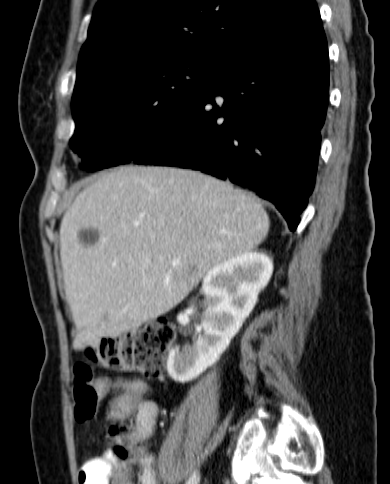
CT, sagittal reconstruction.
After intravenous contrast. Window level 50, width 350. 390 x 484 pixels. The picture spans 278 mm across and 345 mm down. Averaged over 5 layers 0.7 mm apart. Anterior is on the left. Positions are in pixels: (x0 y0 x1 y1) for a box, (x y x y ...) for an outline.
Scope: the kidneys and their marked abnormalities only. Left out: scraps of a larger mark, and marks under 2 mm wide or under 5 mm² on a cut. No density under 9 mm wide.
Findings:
The right renal parenchyma is at (165 249 274 385).
No focal abnormality is recorded in the right kidney on this cut.